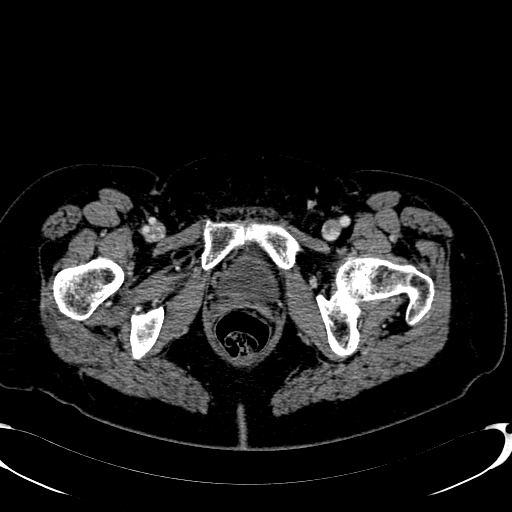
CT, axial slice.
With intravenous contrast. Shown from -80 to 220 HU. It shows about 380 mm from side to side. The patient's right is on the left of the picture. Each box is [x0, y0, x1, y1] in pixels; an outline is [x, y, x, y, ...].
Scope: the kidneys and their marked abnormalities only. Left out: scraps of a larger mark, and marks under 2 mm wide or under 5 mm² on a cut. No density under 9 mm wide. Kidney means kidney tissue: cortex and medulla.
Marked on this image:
No kidney is on this slice, which lies about 18 cm below the level of the kidneys.